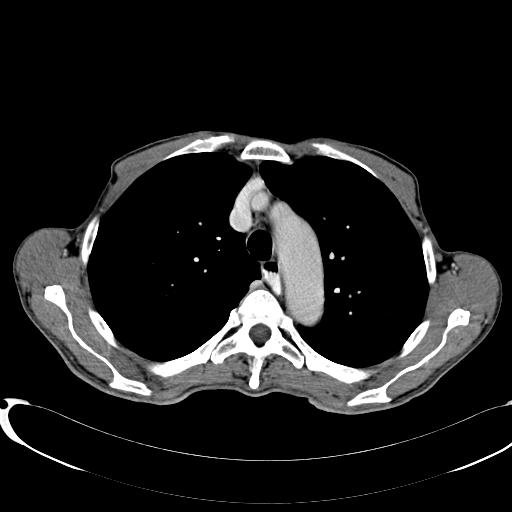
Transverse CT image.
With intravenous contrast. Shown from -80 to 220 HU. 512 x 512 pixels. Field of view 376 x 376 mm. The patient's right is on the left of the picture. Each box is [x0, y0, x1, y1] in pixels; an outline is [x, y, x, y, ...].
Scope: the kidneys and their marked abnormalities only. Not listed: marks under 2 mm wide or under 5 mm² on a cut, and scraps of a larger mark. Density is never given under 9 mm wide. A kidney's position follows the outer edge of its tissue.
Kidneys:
This slice is about 19 cm above the level of the kidneys and shows no kidney.